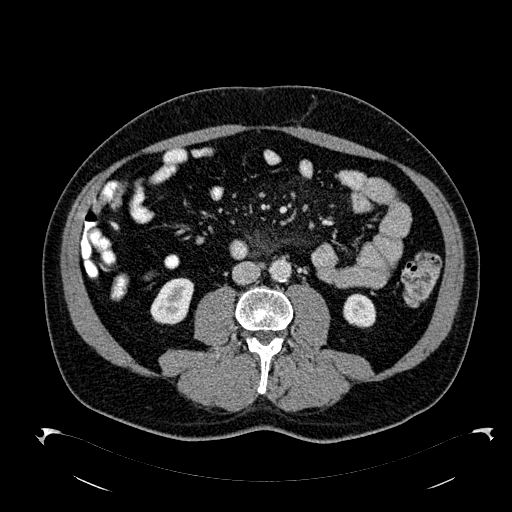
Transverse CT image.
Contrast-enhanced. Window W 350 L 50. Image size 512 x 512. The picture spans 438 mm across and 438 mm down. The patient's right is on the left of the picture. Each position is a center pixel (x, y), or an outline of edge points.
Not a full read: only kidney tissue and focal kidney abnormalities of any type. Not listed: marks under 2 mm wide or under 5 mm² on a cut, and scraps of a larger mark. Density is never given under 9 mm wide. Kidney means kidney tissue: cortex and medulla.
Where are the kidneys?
Right kidney tissue: outline (177, 278) (188, 279) (193, 287) (191, 301) (188, 305) (184, 318) (174, 323) (165, 323) (154, 319) (152, 315) (152, 308) (157, 295) (163, 286) (171, 282) (169, 280), at the level of its lower pole. Left kidney tissue: outline (356, 294) (363, 294) (361, 295) (367, 298) (372, 305) (375, 315) (375, 321) (373, 323) (362, 326) (347, 320) (345, 315) (346, 302) (350, 297), at the level of its lower pole.
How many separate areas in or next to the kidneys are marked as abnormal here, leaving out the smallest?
None.
No focal abnormality is marked in either kidney on this image.